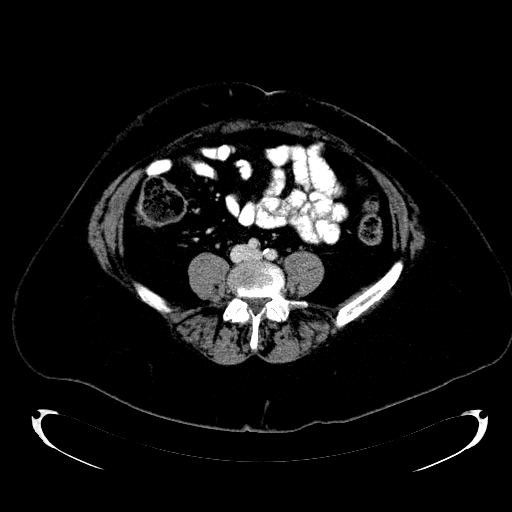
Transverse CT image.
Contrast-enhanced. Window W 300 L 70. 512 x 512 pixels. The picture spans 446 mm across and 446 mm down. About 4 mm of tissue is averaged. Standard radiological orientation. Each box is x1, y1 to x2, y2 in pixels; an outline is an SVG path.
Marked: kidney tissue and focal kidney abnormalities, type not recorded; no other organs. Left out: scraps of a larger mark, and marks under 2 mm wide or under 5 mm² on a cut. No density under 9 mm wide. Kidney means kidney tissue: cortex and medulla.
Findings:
This slice is less than 3 cm below the level of the kidneys and shows no kidney.